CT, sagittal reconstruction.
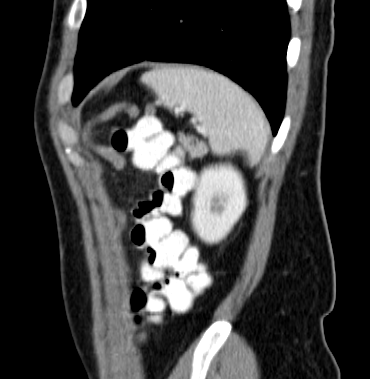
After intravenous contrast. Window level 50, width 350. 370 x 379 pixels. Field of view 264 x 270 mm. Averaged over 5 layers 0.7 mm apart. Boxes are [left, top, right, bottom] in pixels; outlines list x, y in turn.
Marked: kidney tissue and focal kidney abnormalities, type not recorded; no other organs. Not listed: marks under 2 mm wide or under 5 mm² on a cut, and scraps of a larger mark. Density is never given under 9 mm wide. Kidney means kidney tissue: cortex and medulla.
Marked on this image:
The left renal parenchyma is at [189, 162, 248, 246].
No abnormality is recorded in the left kidney on this cut.